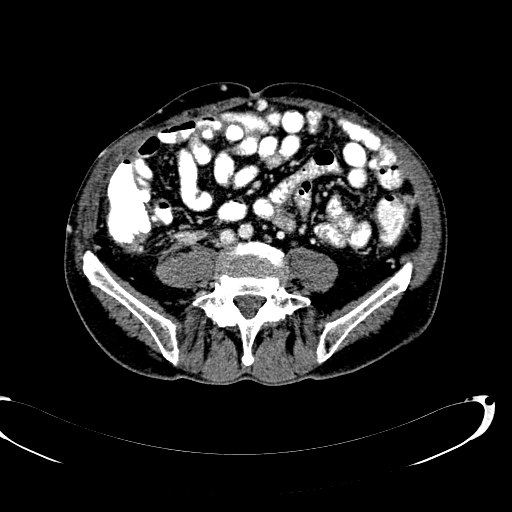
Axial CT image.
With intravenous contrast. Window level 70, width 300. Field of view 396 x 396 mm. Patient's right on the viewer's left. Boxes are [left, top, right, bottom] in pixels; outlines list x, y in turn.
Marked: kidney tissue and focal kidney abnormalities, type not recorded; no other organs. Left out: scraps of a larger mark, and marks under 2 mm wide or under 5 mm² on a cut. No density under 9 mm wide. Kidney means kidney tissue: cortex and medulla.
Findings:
The slice lies below the level of the kidney, by roughly 3 cm; no kidney tissue is cut.